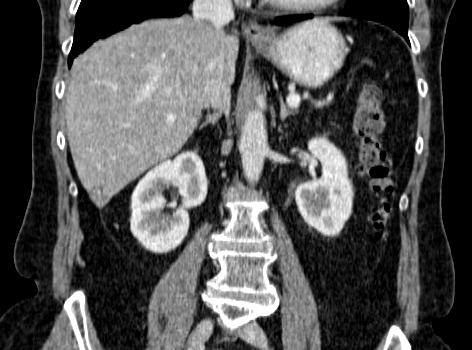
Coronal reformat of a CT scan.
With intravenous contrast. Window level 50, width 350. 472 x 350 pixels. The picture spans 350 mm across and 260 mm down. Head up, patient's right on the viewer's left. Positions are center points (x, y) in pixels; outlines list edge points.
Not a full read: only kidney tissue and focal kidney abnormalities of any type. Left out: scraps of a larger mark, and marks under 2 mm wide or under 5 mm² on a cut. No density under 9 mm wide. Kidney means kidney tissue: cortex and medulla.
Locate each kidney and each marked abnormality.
Right kidney tissue: outline (185, 150) (193, 150) (203, 162) (206, 177) (208, 180) (207, 194) (204, 197) (203, 201) (199, 204) (199, 206) (196, 206) (189, 211) (188, 215) (190, 221) (188, 232) (183, 237) (181, 242) (171, 251) (167, 251) (165, 253) (156, 253) (154, 251) (149, 251) (131, 232) (131, 196) (144, 176) (157, 164) (164, 160) (173, 160). Left kidney tissue: outline (317, 137) (321, 137) (329, 141) (341, 152) (345, 158) (347, 176) (353, 188) (353, 204) (351, 206) (350, 216) (338, 236) (324, 236) (314, 228) (312, 228) (305, 222) (296, 204) (295, 192) (297, 186) (305, 180) (309, 180) (311, 178) (319, 178) (322, 175) (322, 165) (314, 156) (310, 155) (311, 153) (308, 151) (308, 144) (310, 140).
No focal abnormality is recorded in either kidney on this cut.